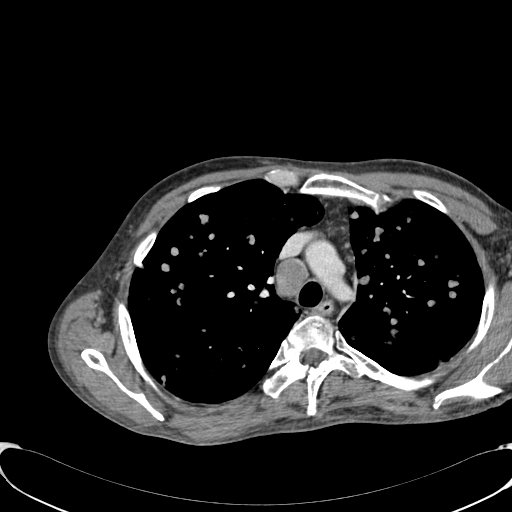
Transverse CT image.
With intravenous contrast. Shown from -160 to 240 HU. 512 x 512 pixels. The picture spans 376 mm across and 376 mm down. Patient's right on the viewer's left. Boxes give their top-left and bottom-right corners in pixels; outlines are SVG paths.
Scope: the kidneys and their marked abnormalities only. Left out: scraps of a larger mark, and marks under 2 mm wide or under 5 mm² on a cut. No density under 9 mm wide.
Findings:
This slice is about 19 cm above the level of the kidneys and shows no kidney.